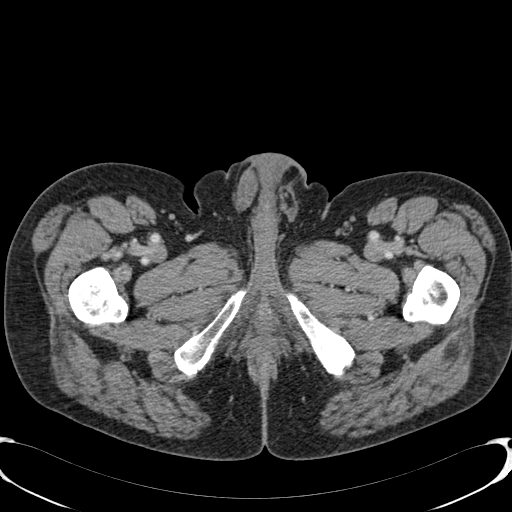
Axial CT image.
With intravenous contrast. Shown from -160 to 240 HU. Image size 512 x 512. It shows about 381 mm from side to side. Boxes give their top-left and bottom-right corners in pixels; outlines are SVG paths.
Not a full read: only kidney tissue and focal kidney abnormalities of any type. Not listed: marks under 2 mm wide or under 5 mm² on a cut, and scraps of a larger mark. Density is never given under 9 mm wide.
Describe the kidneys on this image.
No kidney is on this slice, which lies about 24 cm below the level of the kidneys.